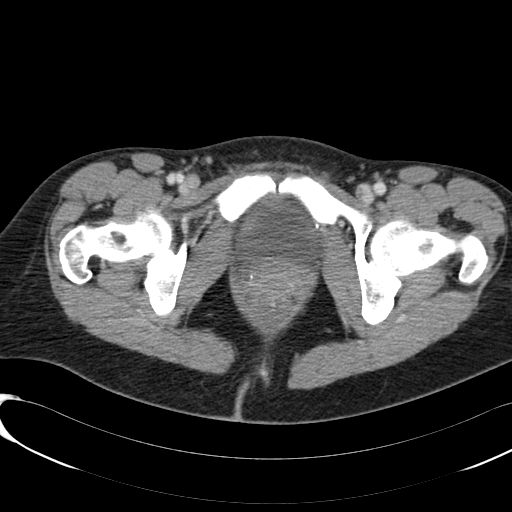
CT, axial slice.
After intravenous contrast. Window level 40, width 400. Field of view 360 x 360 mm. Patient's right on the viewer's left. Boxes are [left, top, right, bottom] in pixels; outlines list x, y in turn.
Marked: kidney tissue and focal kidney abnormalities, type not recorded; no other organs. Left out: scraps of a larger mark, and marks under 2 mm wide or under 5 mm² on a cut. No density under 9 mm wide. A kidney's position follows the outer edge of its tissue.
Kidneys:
No kidney is on this slice, which lies about 18 cm below the level of the kidneys.